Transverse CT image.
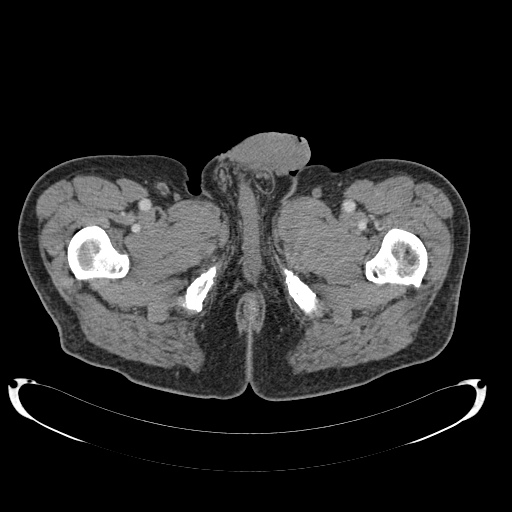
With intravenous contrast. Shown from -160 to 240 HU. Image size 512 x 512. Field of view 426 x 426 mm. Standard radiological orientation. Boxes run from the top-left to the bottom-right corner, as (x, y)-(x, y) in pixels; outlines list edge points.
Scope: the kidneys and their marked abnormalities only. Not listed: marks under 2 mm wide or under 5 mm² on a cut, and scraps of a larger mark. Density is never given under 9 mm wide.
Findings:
The slice lies below the level of the kidneys, by roughly 23 cm; no kidney tissue is cut.